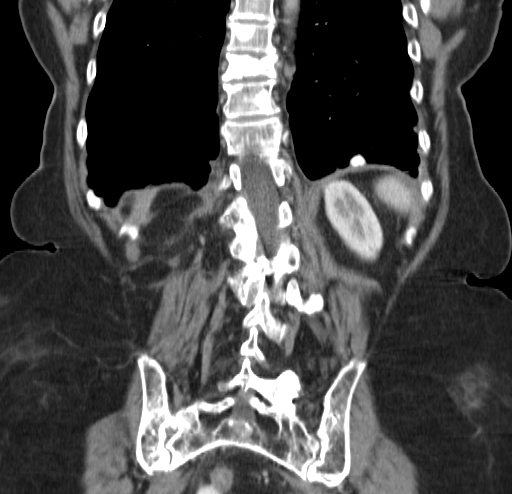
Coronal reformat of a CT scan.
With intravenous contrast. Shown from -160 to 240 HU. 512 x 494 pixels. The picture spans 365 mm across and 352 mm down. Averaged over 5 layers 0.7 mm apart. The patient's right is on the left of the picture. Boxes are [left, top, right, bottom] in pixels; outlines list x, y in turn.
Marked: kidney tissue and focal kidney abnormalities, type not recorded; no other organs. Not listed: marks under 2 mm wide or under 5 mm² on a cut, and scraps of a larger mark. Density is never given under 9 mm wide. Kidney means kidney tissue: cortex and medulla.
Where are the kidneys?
No right kidney on this image. Left kidney [322, 177, 385, 261].
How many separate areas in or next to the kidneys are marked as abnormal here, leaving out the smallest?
None.
The left kidney shows no marked focal lesion here.